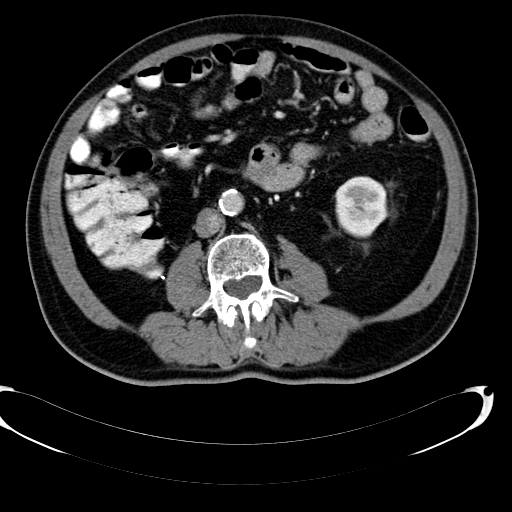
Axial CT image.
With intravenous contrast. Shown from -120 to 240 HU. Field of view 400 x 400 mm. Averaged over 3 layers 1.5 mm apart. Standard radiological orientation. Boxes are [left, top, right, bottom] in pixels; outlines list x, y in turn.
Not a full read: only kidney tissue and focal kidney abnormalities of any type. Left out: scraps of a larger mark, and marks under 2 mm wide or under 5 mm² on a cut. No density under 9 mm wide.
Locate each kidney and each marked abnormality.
The right kidney is not seen on this cut. Left kidney tissue: [335, 175, 389, 239], cut through its lower third.
No abnormality is recorded in the left kidney on this cut.